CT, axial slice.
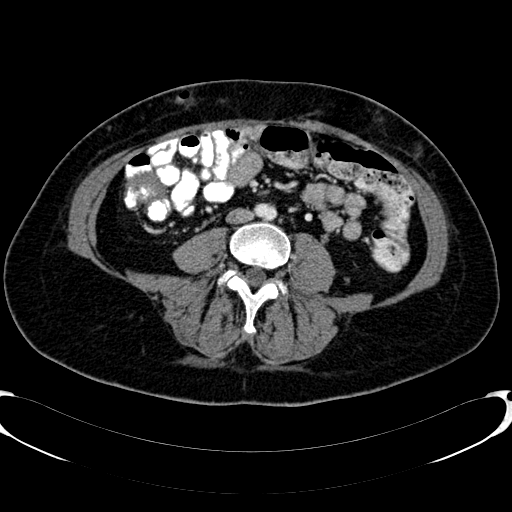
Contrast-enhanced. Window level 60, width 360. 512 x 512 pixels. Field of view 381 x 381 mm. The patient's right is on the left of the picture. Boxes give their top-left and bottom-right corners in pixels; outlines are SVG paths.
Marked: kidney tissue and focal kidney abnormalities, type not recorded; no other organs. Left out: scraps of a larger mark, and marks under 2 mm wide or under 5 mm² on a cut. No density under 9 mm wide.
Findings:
The slice lies below the level of the kidneys, by less than 3 cm; no kidney tissue is cut.